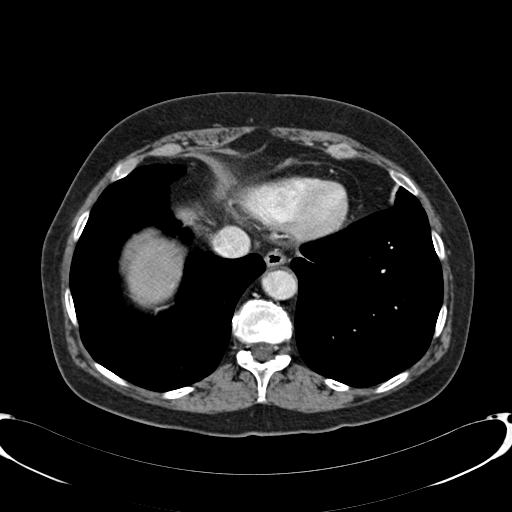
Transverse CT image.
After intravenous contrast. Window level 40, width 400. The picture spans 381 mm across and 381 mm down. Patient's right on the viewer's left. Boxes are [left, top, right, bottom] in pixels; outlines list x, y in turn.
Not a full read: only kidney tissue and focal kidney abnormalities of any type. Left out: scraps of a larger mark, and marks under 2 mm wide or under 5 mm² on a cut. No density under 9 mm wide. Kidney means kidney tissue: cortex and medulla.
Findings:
The slice lies above the level of the kidney, by roughly 3 cm; no kidney tissue is cut.